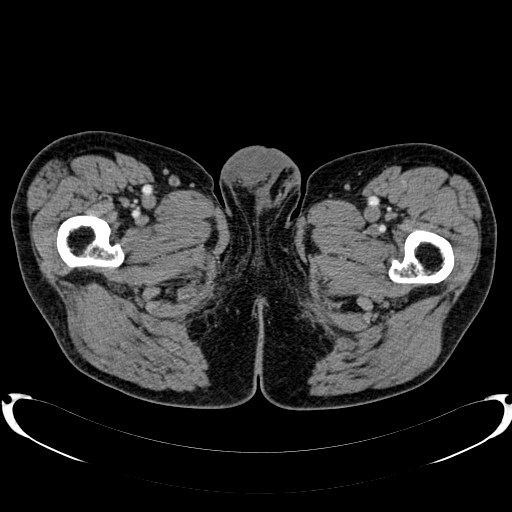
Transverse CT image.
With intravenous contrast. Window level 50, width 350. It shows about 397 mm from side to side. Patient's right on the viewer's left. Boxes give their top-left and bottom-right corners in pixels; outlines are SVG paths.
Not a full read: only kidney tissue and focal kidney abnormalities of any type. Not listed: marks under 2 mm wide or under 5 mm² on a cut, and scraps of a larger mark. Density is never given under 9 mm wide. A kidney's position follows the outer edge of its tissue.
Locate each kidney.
No kidney is on this slice, which lies about 24 cm below the level of the kidneys.
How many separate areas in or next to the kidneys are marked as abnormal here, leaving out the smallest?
None.